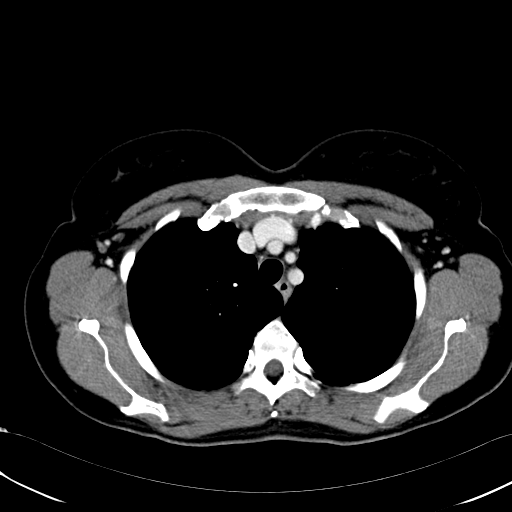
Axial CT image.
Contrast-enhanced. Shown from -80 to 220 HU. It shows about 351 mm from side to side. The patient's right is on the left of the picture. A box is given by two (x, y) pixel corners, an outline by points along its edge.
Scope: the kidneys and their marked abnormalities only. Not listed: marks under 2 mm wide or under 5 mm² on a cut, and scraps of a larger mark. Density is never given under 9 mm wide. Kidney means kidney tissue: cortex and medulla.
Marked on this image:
This slice is about 18 cm above the level of the kidneys and shows no kidney.